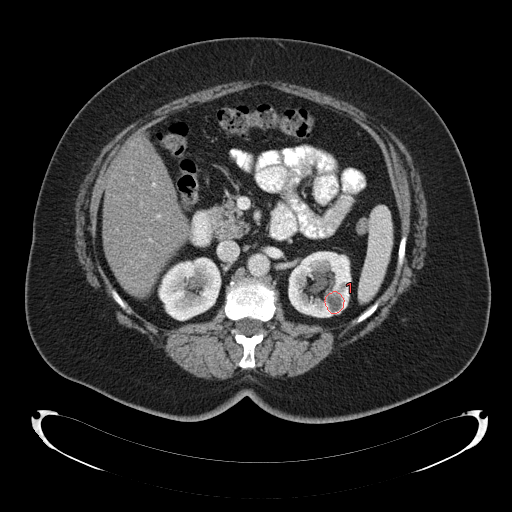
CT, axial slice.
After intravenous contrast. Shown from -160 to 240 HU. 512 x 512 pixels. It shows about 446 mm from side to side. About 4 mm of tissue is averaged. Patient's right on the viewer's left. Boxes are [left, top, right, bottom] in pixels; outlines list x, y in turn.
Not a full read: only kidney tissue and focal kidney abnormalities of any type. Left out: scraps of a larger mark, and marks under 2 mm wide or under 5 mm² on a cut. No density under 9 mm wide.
Right kidney tissue: [158, 256, 224, 323], at the level of its upper pole. Left kidney [286, 249, 353, 320].
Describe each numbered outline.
1. Focal abnormality of the left kidney, posterolateral part, 17 x 15 mm, average density 20 HU, lower than the kidney tissue beside it (about 145 HU).
Marked but not outlined on the picture:
The left kidney has a focal abnormality of 7 x 6 mm, lateral part, at [339, 281, 347, 290].